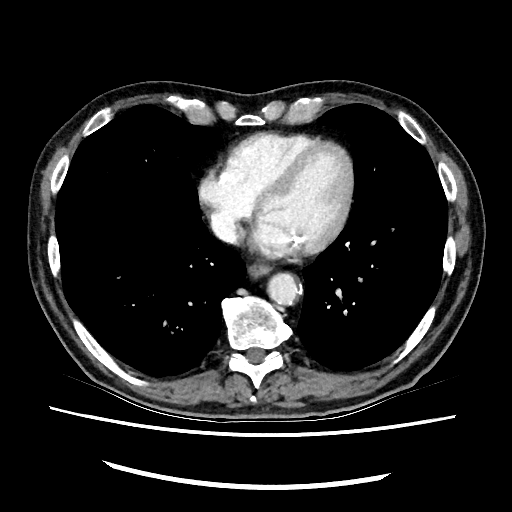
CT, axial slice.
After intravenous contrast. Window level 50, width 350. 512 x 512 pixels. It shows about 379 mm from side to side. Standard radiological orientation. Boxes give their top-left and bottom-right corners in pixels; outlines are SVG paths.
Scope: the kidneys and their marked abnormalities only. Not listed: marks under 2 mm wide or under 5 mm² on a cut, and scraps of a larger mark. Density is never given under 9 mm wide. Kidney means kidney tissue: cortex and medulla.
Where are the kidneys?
The slice lies above the level of the kidneys, by roughly 9 cm; no kidney tissue is cut.
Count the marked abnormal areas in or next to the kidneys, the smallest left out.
None.